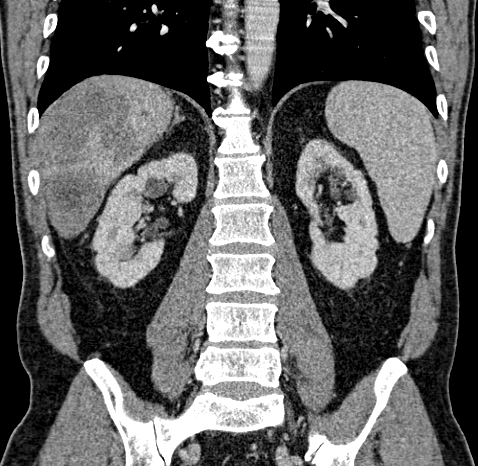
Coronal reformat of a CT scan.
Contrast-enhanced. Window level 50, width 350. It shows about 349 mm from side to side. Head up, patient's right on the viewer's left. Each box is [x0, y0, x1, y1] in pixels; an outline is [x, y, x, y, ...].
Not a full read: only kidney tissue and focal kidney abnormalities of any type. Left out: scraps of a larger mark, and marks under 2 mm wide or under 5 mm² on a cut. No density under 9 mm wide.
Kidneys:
Right kidney tissue: outline [178, 153, 186, 153, 194, 158, 198, 172, 198, 186, 196, 190, 196, 195, 190, 202, 179, 202, 174, 195, 174, 191, 167, 183, 164, 183, 162, 180, 153, 177, 151, 177, 147, 180, 145, 185, 145, 191, 147, 195, 143, 197, 144, 207, 137, 221, 131, 229, 134, 234, 134, 252, 136, 254, 140, 250, 140, 248, 146, 243, 156, 241, 159, 239, 163, 239, 163, 248, 161, 250, 160, 258, 156, 266, 148, 275, 136, 285, 129, 287, 117, 286, 111, 282, 106, 276, 104, 276, 101, 273, 100, 269, 97, 267, 97, 251, 93, 246, 95, 233, 100, 223, 100, 219, 104, 212, 108, 199, 116, 185, 125, 176, 129, 174, 136, 174, 142, 165, 148, 164, 151, 161, 160, 160, 162, 158, 166, 158]. The left renal parenchyma is at [294, 137, 380, 291].
- Focal lesion of the right kidney, 18 mm, outline [150, 177, 162, 179, 165, 183, 169, 184, 167, 191, 162, 196, 158, 196, 155, 198, 148, 197, 145, 192, 145, 184, 147, 179]; average density 15 HU, lower than the kidney tissue beside it (about 105 HU).
No focal lesion is recorded in the left kidney on this cut.